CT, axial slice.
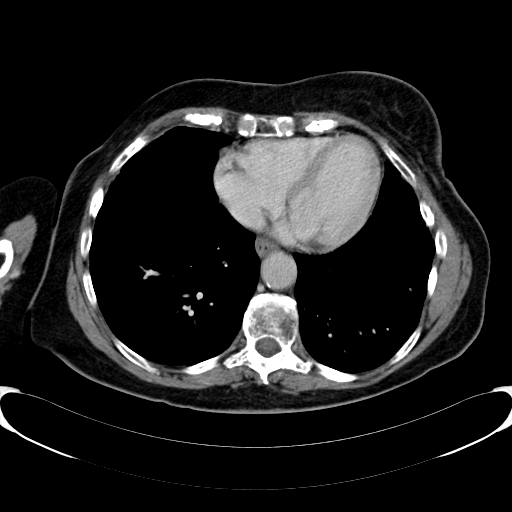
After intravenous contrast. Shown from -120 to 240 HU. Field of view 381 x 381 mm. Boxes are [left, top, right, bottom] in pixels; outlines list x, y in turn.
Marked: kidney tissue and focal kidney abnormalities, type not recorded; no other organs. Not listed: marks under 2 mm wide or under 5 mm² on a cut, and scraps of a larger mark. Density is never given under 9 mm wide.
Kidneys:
The slice lies above the level of the kidneys, by roughly 4 cm; no kidney tissue is cut.